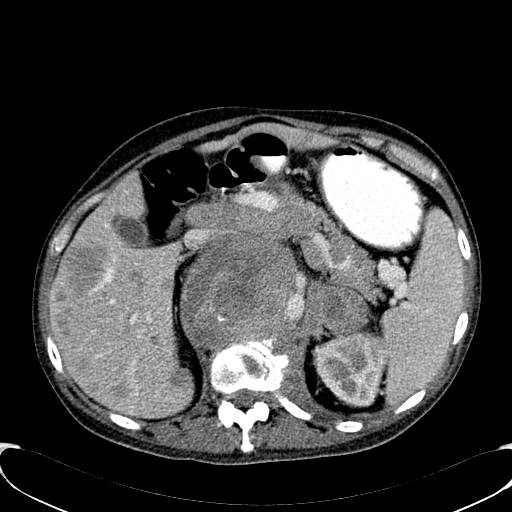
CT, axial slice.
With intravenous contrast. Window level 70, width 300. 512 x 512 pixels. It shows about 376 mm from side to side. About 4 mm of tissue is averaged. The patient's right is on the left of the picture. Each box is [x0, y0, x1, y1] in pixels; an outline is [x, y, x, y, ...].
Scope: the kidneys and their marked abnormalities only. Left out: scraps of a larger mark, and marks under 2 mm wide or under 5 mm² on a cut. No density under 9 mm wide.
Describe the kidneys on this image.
The right kidney ends at about this level. Left kidney tissue: outline [360, 334, 375, 336, 382, 346, 384, 353, 383, 371, 379, 389, 374, 400, 367, 406, 358, 406, 348, 403, 332, 392, 320, 376, 316, 364, 318, 351, 324, 345, 342, 338, 348, 338]; the slice crosses its upper pole.